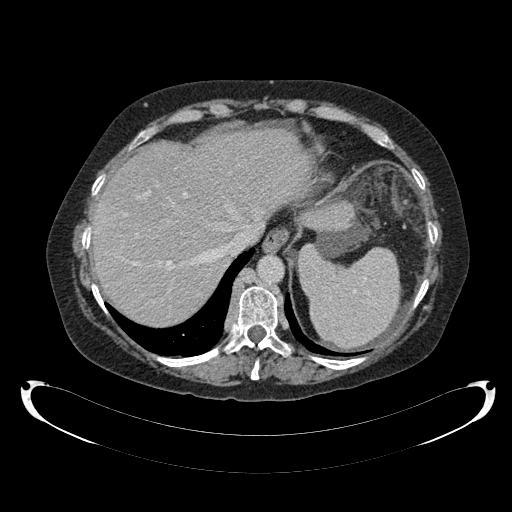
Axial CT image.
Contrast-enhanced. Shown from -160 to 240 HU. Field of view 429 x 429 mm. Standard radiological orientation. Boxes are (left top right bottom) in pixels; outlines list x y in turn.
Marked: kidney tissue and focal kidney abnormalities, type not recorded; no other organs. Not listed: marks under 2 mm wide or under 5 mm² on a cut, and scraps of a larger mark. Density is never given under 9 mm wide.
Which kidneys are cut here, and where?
This slice is roughly 4 cm above the level of the kidney and shows no kidney.
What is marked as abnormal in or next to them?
None.